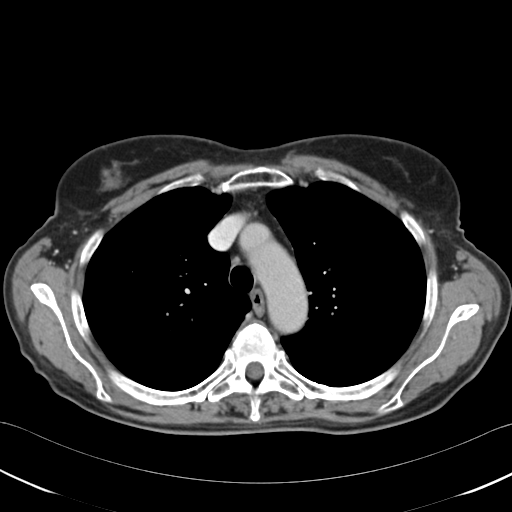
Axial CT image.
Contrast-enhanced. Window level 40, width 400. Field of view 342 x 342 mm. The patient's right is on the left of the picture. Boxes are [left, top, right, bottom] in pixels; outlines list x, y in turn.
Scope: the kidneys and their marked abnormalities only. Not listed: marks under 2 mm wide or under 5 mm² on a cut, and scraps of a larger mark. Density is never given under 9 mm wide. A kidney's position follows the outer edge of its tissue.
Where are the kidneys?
This slice is roughly 20 cm above the level of the kidneys and shows no kidney.
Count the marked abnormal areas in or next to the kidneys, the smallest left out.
None.